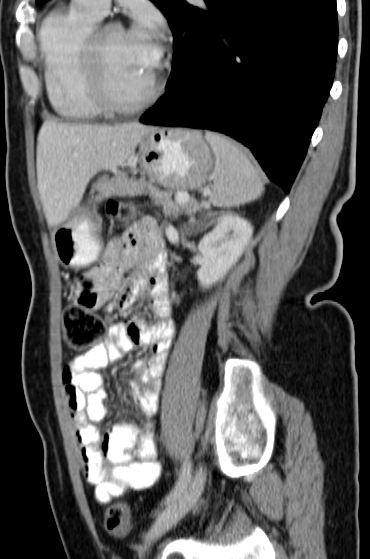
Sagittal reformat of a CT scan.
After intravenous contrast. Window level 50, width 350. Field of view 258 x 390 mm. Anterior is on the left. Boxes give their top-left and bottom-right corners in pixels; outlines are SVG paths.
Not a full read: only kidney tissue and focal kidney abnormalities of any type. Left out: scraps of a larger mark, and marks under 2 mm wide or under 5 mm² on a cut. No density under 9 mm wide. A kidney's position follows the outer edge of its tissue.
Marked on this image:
Left kidney x1=196 y1=213 x2=254 y2=291.
No focal lesion is recorded in the left kidney on this cut.